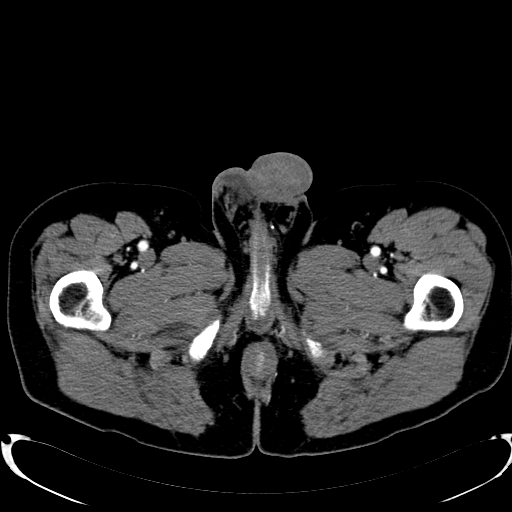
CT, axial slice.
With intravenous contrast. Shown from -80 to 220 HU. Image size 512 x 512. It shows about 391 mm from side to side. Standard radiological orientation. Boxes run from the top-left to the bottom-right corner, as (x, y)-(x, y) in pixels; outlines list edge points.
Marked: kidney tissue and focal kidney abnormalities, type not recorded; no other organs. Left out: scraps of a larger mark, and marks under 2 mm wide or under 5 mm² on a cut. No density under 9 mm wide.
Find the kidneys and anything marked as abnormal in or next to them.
No kidney is on this slice, which lies roughly 24 cm below the level of the kidney.